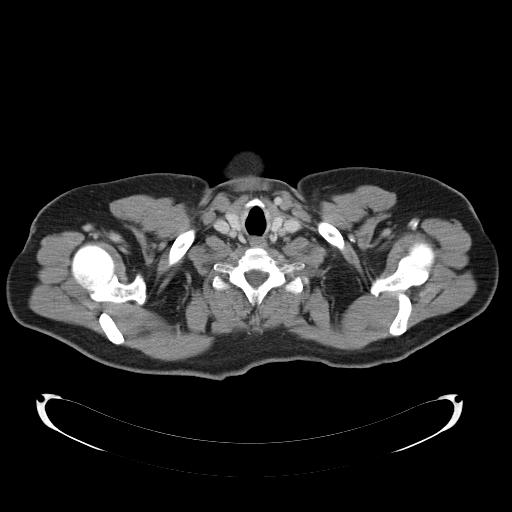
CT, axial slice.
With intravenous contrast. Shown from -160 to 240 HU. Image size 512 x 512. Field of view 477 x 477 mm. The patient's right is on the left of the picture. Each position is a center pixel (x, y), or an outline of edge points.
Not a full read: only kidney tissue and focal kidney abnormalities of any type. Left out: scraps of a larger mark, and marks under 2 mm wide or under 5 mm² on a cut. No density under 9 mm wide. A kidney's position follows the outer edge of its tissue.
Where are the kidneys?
The slice lies above the level of the kidneys, by about 26 cm; no kidney tissue is cut.
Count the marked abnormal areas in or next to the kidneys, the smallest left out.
None.